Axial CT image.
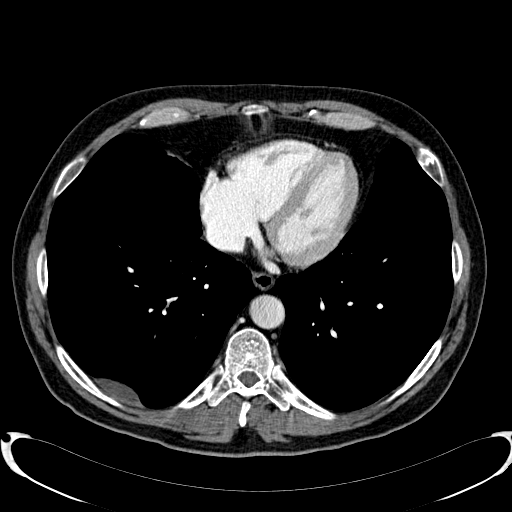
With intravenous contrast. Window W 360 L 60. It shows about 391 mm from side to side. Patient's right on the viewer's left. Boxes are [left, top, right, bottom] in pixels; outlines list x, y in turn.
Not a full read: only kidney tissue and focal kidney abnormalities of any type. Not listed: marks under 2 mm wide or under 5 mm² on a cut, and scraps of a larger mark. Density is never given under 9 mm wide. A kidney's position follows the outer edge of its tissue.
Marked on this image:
This slice is about 10 cm above the level of the kidney and shows no kidney.